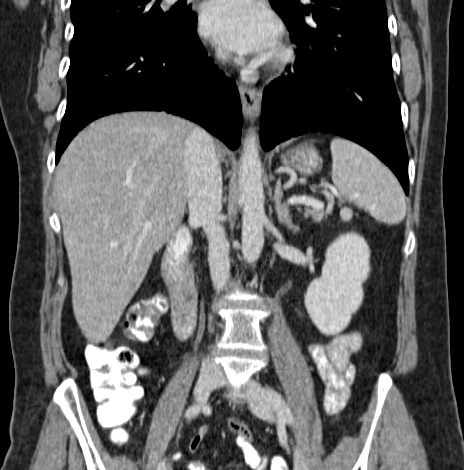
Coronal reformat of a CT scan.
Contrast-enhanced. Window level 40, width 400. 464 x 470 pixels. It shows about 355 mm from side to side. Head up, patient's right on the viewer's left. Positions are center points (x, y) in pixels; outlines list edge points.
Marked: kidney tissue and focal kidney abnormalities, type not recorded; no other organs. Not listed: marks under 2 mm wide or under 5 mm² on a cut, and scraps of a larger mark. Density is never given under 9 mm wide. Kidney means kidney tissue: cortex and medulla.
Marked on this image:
The right kidney is not seen on this cut. Left kidney tissue: outline (343, 235) (358, 235) (361, 239) (366, 241) (370, 249) (370, 258) (368, 260) (370, 263) (370, 270) (368, 272) (366, 280) (363, 283) (363, 298) (358, 310) (353, 314) (349, 323) (343, 331) (337, 335) (325, 335) (316, 327) (308, 313) (306, 307) (306, 294) (311, 282) (319, 278) (323, 273) (323, 268) (326, 260) (326, 253) (328, 249) (333, 244) (334, 241) (340, 239).
No focal lesion is recorded in the left kidney on this cut.